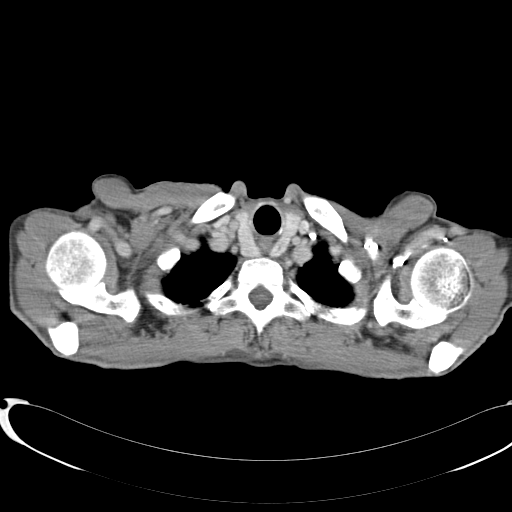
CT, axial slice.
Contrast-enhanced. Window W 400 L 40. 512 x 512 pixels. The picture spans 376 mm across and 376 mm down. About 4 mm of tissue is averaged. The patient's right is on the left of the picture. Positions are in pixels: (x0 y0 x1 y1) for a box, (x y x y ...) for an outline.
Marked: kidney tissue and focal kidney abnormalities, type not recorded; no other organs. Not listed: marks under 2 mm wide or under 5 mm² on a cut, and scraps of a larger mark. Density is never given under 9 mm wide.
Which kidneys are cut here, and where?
The slice lies above the level of the kidneys, by about 25 cm; no kidney tissue is cut.
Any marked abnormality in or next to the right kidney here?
No.
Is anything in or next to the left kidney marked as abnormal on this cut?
No.